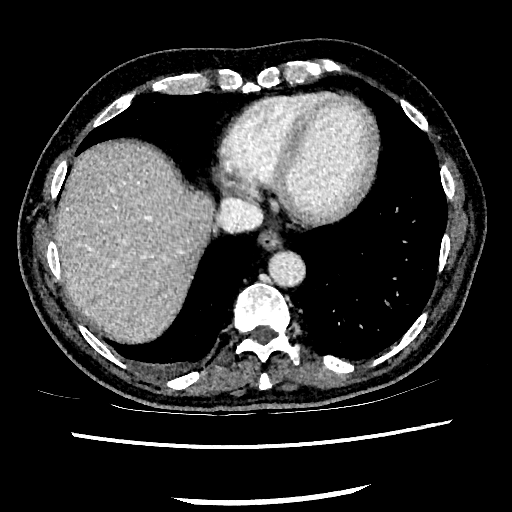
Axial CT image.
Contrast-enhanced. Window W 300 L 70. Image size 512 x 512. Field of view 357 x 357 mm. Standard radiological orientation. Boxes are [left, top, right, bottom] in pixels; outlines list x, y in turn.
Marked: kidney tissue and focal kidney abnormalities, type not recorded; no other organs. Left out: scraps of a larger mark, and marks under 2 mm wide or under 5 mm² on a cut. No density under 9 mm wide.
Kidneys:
This slice is roughly 6 cm above the level of the kidneys and shows no kidney.